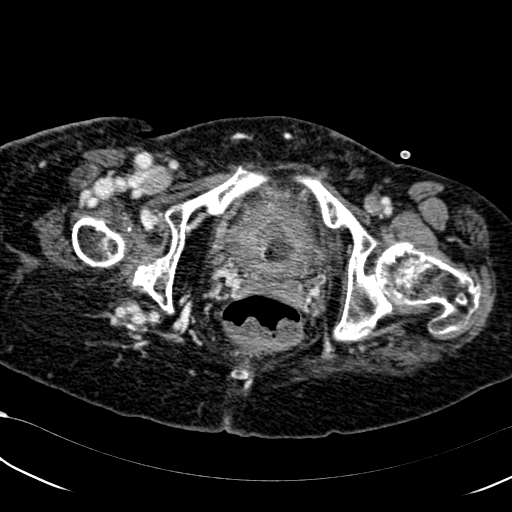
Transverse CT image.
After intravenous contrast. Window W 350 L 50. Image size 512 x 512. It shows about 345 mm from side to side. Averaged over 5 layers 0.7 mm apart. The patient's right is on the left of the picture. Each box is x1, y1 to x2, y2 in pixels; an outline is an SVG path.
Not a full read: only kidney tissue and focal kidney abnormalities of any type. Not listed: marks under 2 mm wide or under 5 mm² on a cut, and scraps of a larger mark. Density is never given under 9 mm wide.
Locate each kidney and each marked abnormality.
This slice is about 19 cm below the level of the kidney and shows no kidney.